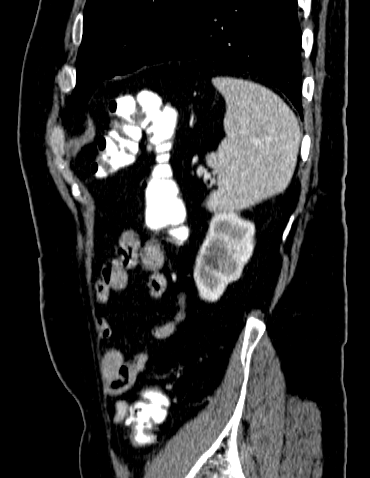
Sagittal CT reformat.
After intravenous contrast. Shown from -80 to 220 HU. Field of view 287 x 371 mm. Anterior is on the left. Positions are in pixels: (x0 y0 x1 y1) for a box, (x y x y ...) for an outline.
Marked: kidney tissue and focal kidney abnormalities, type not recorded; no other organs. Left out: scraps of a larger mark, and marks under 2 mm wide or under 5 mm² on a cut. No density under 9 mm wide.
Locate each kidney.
Left kidney tissue: (192 213 257 304).
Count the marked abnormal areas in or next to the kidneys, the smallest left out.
None.
The left kidney shows no marked focal abnormality here.